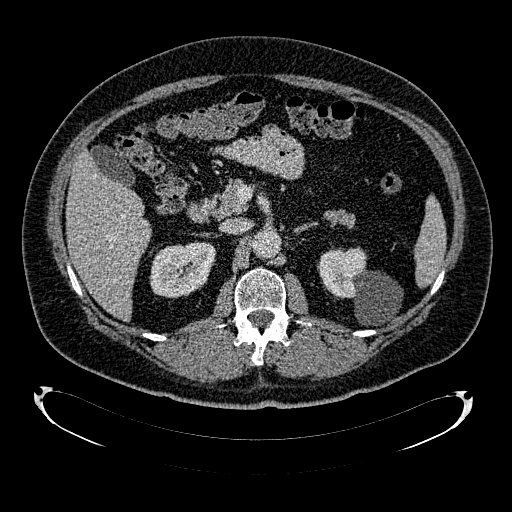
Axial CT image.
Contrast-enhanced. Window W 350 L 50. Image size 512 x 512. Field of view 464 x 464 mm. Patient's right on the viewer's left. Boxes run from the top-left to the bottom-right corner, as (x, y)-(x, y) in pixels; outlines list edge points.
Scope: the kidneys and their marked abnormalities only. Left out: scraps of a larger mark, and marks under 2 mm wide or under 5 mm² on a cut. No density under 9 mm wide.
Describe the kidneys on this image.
Right kidney (148, 240)-(218, 300), cut through its upper pole. Left kidney tissue: outline (359, 248) (363, 251) (365, 255) (366, 264) (365, 269) (354, 278) (353, 284) (356, 289) (355, 296) (353, 298) (348, 298) (333, 295) (327, 290) (320, 277) (320, 258) (323, 254) (329, 251) (346, 252) (350, 249).
Lesion of the left kidney, posterolateral part, 52 mm, outline (366, 271) (380, 271) (383, 276) (384, 274) (397, 282) (403, 290) (402, 301) (399, 304) (400, 308) (394, 316) (395, 318) (393, 321) (387, 321) (378, 326) (366, 326) (361, 324) (355, 316) (354, 296) (356, 295) (356, 290) (353, 285) (353, 280) (354, 277); attenuation near 0 HU, near water density, hypodense to the adjacent parenchyma (110 HU).
No focal abnormality is marked in the right kidney on this image.